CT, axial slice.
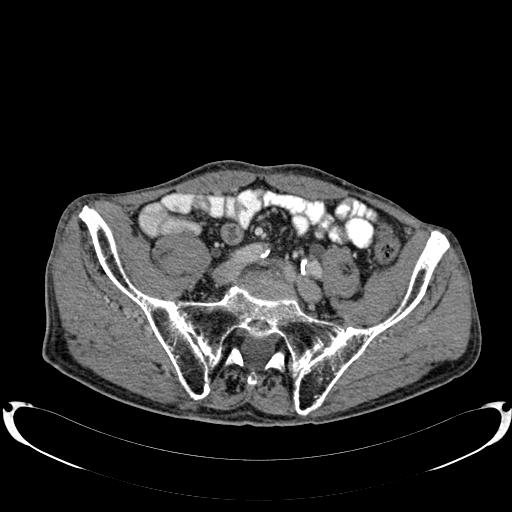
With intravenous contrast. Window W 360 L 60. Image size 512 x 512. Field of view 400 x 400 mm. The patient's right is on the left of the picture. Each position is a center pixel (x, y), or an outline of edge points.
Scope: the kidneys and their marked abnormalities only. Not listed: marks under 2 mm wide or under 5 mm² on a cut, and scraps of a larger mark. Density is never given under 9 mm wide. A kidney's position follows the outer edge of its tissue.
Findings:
This slice is roughly 6 cm below the level of the kidneys and shows no kidney.